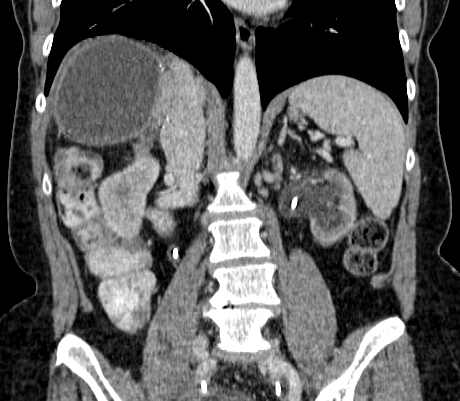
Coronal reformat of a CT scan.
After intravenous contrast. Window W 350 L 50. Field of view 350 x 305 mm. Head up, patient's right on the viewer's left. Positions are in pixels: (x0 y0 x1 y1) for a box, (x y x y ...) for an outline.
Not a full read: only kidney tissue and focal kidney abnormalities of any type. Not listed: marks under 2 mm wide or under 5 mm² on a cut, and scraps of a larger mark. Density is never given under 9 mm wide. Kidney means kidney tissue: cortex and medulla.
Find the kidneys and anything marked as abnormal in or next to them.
Right kidney tissue: outline (138 160 153 160 156 162 159 168 159 174 156 179 157 181 149 189 149 193 144 195 144 209 140 216 136 231 131 235 121 235 118 231 116 231 108 225 100 208 103 206 100 199 100 190 106 178 134 164). Left kidney tissue: outline (327 170 335 170 337 172 341 172 346 176 351 184 354 200 356 202 356 217 355 223 350 231 340 241 333 245 325 246 321 245 313 235 310 222 315 219 322 227 326 229 332 229 341 222 342 213 337 197 335 195 332 195 336 192 336 189 330 187 330 185 325 180 324 176 327 173).
No abnormality is recorded in either kidney on this cut.